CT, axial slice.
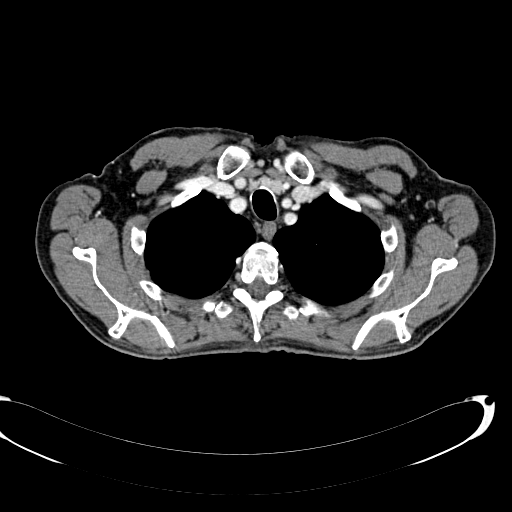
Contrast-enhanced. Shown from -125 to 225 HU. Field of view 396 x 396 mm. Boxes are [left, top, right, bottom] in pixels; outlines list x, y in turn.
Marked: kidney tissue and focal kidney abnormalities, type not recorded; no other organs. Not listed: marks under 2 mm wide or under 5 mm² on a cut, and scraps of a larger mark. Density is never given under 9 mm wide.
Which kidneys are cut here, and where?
The slice lies above the level of the kidney, by roughly 24 cm; no kidney tissue is cut.
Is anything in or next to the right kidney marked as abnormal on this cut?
No.
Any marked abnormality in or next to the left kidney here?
No.